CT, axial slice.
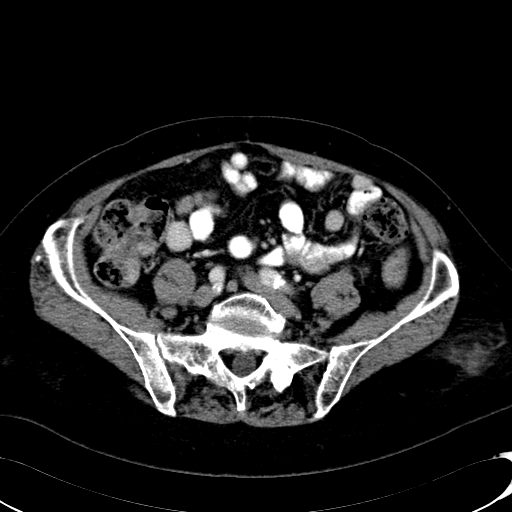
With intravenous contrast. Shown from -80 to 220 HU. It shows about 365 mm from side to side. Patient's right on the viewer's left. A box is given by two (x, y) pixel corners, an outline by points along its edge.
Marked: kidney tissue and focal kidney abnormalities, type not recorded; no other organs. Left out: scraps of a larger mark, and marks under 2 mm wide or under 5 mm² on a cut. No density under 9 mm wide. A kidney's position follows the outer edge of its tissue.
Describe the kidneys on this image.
This slice is roughly 4 cm below the level of the kidneys and shows no kidney.